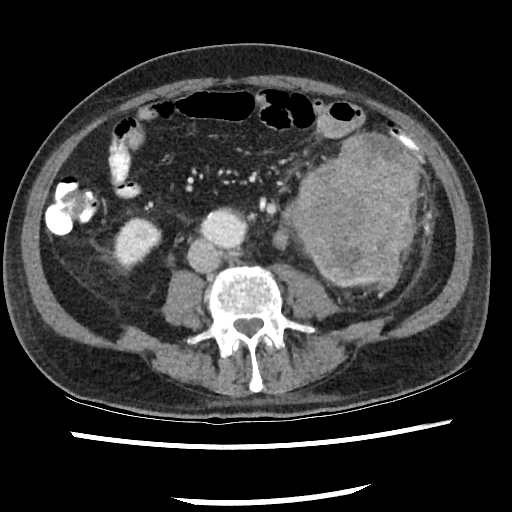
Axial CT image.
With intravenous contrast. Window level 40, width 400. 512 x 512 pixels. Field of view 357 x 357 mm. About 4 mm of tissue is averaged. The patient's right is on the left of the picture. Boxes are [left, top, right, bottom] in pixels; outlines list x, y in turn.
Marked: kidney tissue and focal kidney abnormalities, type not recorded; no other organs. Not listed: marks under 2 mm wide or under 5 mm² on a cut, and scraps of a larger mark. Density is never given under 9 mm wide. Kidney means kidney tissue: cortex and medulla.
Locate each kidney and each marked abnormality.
Right kidney tissue: [111, 216, 163, 272], cut through its lower third. No left kidney tissue is outlined on this cut, only the abnormality.
The left kidney has an abnormality of 11.0 x 10.1 cm, outline [357, 134, 377, 134, 392, 139, 409, 153, 418, 164, 416, 209, 413, 219, 413, 236, 409, 248, 399, 256, 399, 263, 401, 266, 399, 279, 394, 286, 389, 289, 380, 289, 378, 283, 372, 283, 360, 287, 344, 287, 333, 284, 315, 266, 309, 256, 302, 250, 297, 236, 287, 226, 284, 225, 281, 220, 283, 208, 299, 195, 300, 187, 306, 176, 325, 163, 335, 159, 341, 152, 346, 140]; attenuation near 70 HU.
The right kidney shows no marked abnormality here.